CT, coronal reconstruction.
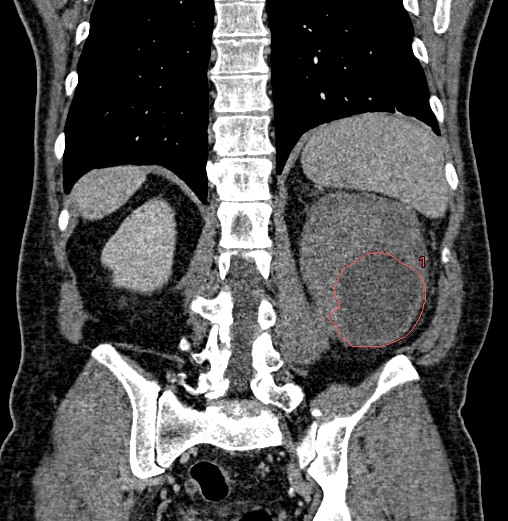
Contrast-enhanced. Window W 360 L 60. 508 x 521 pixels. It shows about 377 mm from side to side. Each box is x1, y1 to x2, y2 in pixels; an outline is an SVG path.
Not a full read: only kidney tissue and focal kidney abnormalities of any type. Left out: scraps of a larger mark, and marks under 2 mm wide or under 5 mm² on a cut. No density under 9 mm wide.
Right kidney x1=101 y1=198 x2=177 y2=289. Left kidney tissue: outline M352 193H364L381 196L399 203L412 211L420 224L429 255L425 275V283L412 269L400 265L398 262L389 256L381 254L370 255L359 263L348 267L343 272L336 287L337 296L342 308L331 315L330 317L339 326L341 335L352 344L348 345L336 340L320 324L317 301L308 287L299 268L297 253L300 235L313 208L320 201L328 197Z.
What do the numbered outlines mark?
1. 74 mm lesion of the left kidney, lateral part, average density 10 HU.